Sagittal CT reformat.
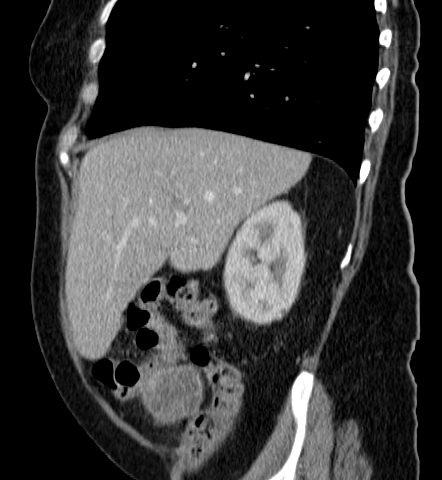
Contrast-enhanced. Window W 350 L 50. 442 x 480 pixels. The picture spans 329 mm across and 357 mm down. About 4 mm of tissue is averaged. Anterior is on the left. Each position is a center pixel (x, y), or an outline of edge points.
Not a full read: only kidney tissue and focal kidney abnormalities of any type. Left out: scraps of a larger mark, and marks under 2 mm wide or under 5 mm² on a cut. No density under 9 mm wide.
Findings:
Right kidney tissue: outline (277, 202) (288, 203) (302, 221) (304, 247) (304, 264) (302, 278) (296, 293) (296, 298) (291, 307) (283, 312) (282, 318) (277, 319) (271, 323) (253, 323) (236, 315) (230, 305) (224, 282) (226, 258) (237, 234) (245, 221) (254, 215) (256, 212) (267, 207) (269, 204).
[{"finding": "abnormality", "kidney": "right", "notes": "under 5 mm on this cut", "location": "center (284, 312)"}]